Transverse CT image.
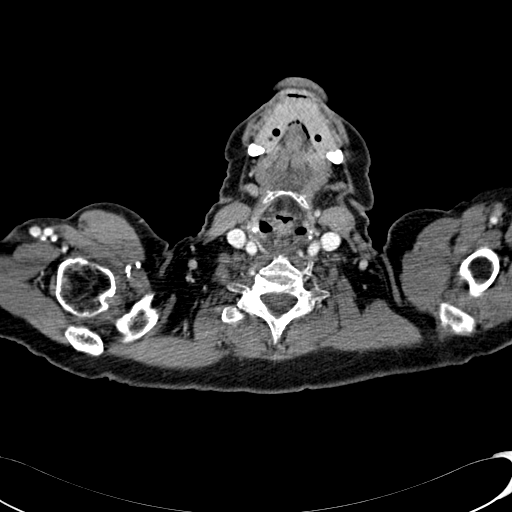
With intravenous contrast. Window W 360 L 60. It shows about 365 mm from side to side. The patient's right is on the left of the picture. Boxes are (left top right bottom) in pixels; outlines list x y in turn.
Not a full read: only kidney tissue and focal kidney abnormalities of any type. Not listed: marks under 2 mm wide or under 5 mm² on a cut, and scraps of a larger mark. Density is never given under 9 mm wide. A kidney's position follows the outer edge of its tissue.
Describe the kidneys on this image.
The slice lies above the level of the kidneys, by roughly 26 cm; no kidney tissue is cut.